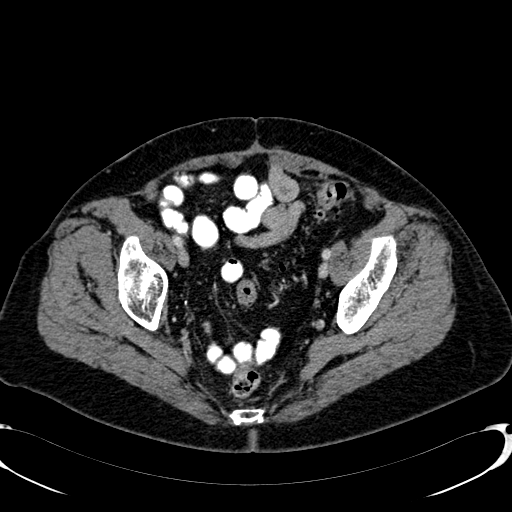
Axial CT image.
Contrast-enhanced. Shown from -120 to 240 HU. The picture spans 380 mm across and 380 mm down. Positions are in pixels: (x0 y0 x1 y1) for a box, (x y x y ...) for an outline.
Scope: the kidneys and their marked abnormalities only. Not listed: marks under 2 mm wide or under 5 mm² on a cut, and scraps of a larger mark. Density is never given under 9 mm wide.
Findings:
This slice is about 12 cm below the level of the kidneys and shows no kidney.